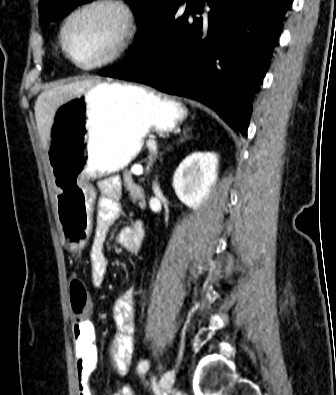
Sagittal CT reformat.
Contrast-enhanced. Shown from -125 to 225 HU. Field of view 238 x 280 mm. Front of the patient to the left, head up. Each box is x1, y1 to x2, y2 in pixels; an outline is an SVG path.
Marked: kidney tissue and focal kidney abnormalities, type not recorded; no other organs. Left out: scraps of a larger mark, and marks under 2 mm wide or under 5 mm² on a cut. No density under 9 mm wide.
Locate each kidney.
Left kidney tissue: x1=171 y1=150 x2=219 y2=209.
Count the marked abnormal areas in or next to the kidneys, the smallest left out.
None.
The left kidney shows no marked lesion here.